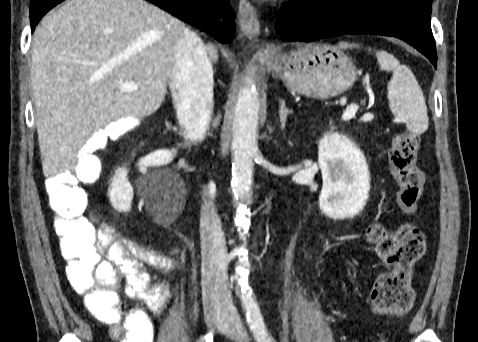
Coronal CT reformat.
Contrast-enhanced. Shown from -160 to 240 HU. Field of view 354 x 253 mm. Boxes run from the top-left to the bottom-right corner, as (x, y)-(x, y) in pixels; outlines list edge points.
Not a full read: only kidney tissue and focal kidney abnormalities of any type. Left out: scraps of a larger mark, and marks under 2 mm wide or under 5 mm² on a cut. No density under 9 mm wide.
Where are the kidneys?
Right kidney tissue: outline (119, 170) (126, 170) (126, 177) (131, 186) (130, 208) (126, 211) (121, 211) (116, 209) (112, 204) (110, 198) (110, 189) (112, 185) (112, 182) (114, 180) (115, 173). Left kidney tissue: outline (327, 134) (338, 134) (342, 137) (351, 140) (361, 151) (364, 156) (366, 165) (368, 167) (368, 197) (361, 210) (357, 214) (349, 218) (330, 218) (324, 214) (319, 208) (319, 197) (323, 187) (322, 177) (320, 175) (320, 171) (318, 168) (319, 143) (320, 140).
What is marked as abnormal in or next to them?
No focal lesion is recorded in either kidney on this cut.